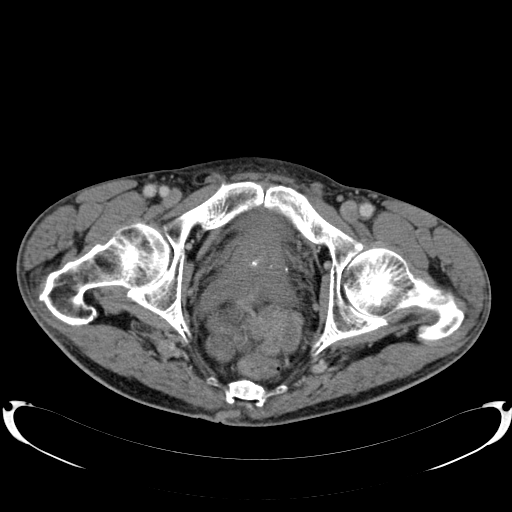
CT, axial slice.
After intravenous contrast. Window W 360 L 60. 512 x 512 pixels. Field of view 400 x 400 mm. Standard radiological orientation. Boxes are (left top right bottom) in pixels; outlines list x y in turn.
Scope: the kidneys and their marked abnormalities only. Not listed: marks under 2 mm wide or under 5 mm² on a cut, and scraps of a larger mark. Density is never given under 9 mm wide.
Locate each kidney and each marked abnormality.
No kidney is on this slice, which lies roughly 15 cm below the level of the kidneys.